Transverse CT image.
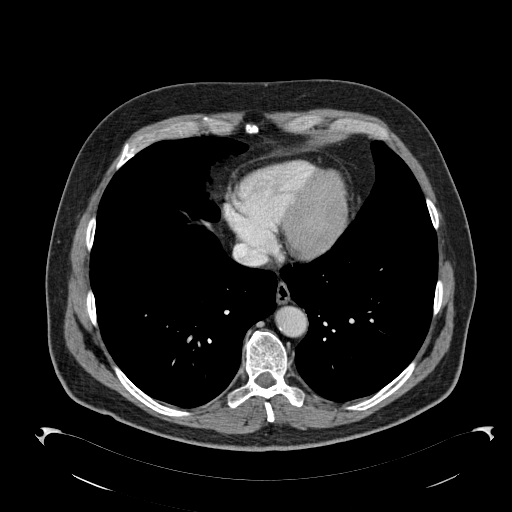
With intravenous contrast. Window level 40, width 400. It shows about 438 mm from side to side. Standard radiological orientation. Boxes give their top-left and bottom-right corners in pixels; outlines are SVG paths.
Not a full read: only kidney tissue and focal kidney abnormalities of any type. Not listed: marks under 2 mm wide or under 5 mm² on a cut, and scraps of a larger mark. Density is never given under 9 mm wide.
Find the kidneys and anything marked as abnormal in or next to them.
This slice is roughly 9 cm above the level of the kidneys and shows no kidney.